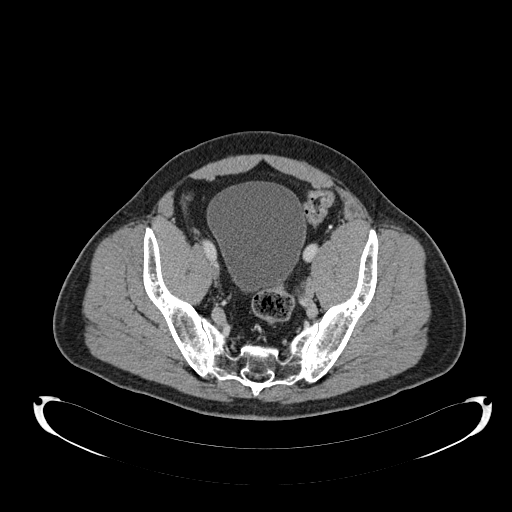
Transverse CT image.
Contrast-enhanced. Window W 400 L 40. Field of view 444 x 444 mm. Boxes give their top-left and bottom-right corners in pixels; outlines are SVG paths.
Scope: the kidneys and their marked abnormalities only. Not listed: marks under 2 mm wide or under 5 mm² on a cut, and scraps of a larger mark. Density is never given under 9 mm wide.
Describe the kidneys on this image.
The slice lies below the level of the kidneys, by about 10 cm; no kidney tissue is cut.